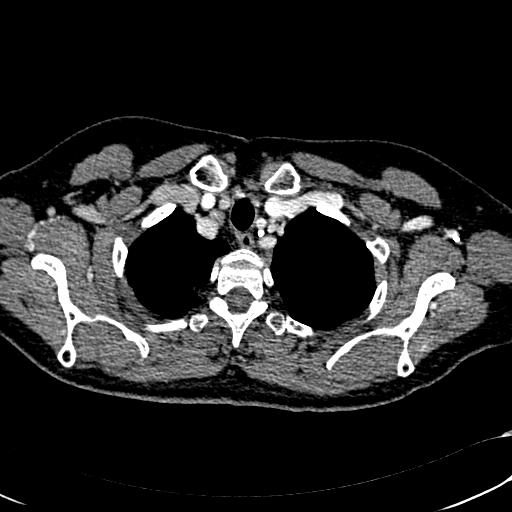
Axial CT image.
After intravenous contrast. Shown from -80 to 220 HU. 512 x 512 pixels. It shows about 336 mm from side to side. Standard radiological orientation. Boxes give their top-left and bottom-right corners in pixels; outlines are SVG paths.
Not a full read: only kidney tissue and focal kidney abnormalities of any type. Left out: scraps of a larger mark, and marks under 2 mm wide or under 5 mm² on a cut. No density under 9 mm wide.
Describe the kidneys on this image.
The slice lies above the level of the kidneys, by roughly 24 cm; no kidney tissue is cut.